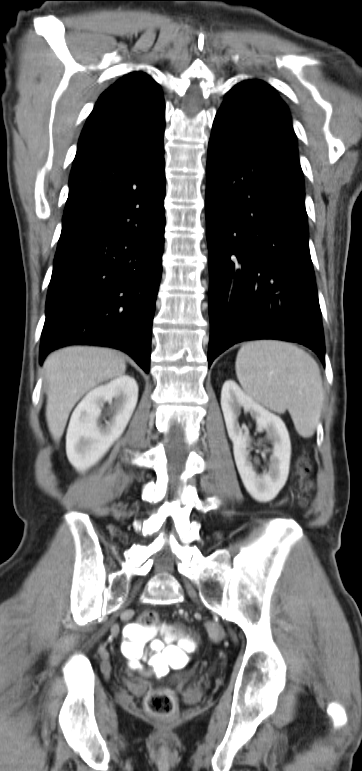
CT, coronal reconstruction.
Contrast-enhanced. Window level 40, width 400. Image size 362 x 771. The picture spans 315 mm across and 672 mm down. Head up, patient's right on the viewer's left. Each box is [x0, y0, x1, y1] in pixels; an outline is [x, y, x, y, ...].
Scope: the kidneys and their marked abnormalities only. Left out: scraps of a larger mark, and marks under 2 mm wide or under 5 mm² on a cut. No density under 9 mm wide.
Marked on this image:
Right kidney tissue: [64, 373, 140, 474]. Left kidney tissue: [218, 377, 294, 505].
No focal abnormality is marked in either kidney on this image.